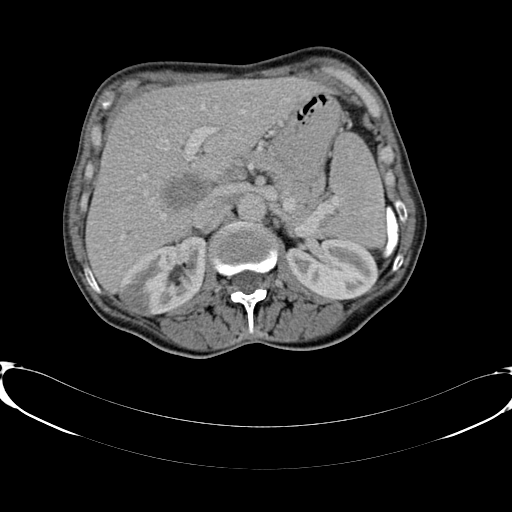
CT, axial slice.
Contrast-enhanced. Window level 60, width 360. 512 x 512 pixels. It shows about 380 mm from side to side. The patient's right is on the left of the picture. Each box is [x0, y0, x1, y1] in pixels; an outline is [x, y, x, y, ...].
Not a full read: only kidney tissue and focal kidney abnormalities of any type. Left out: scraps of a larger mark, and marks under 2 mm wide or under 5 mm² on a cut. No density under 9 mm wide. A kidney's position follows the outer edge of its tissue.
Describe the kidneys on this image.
Right kidney tissue: outline [189, 237, 200, 237, 205, 240, 205, 273, 201, 287, 194, 297, 181, 307, 168, 311, 164, 314, 155, 314, 150, 316, 151, 298, 149, 292, 143, 287, 138, 287, 121, 291, 124, 276, 127, 271, 141, 257, 146, 254, 160, 247, 176, 246]. Left kidney tissue: [286, 238, 379, 302].
28 x 19 mm lesion of the right kidney, posterolateral part, at [118, 286, 152, 317]; mean about 55 HU, lower than the kidney tissue beside it (about 125 HU).
No focal abnormality is marked in the left kidney on this image.